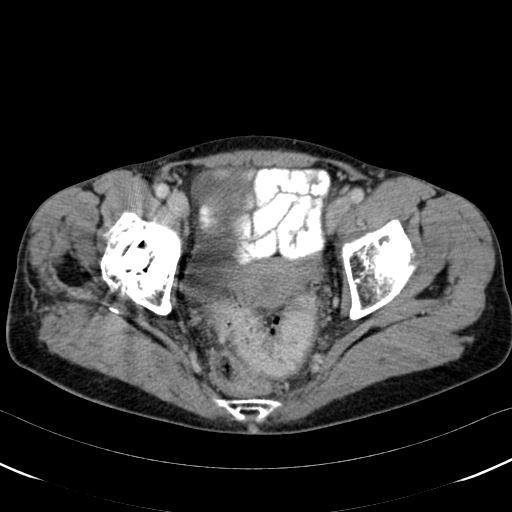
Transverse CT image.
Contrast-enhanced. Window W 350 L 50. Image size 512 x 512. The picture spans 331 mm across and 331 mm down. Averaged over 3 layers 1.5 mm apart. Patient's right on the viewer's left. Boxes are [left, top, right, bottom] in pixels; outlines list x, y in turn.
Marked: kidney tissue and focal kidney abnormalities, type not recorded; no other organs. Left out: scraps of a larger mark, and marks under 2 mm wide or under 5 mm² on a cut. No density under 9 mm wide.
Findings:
The slice lies below the level of the kidneys, by roughly 8 cm; no kidney tissue is cut.